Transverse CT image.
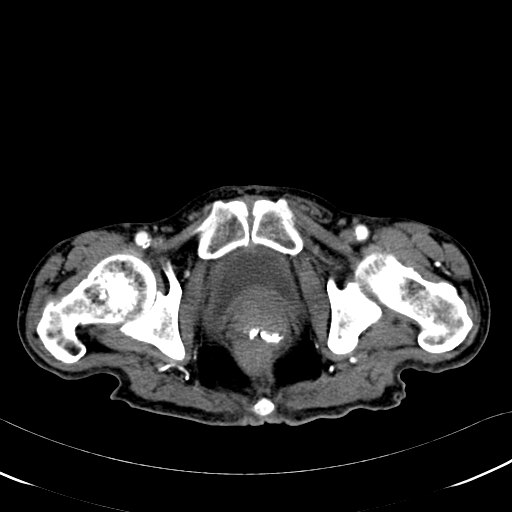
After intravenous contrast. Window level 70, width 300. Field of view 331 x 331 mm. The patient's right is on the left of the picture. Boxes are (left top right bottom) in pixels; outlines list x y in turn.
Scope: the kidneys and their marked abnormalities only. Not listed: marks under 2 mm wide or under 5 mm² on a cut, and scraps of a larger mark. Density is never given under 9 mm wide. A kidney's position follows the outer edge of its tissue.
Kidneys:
No kidney is on this slice, which lies roughly 21 cm below the level of the kidneys.